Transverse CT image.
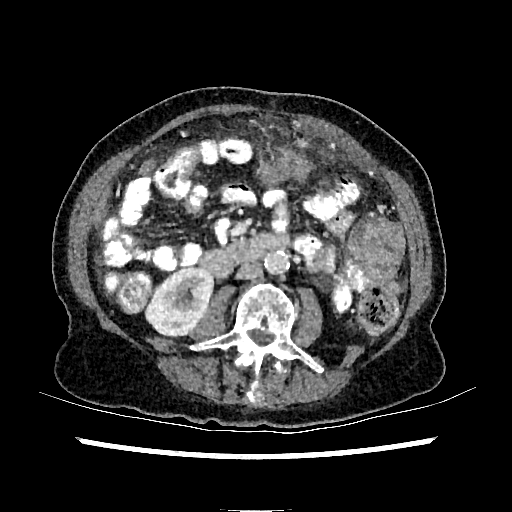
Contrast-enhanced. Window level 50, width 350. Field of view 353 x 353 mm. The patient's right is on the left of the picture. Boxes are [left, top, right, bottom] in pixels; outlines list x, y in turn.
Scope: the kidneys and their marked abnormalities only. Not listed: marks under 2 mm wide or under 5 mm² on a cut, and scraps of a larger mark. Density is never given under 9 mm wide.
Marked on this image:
Right kidney tissue: outline [186, 268, 201, 268, 213, 277, 213, 289, 210, 293, 208, 306, 200, 319, 186, 333, 162, 333, 155, 329, 147, 319, 147, 310, 149, 308, 150, 300, 155, 292, 171, 275]; the slice crosses its lower third. The left kidney ends at about this level.
No focal abnormality is recorded in the right kidney on this cut.